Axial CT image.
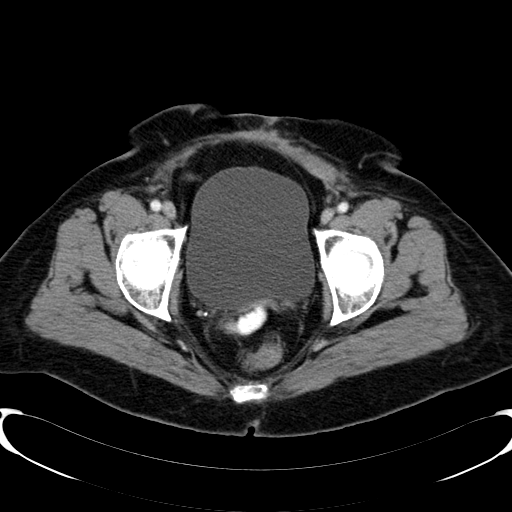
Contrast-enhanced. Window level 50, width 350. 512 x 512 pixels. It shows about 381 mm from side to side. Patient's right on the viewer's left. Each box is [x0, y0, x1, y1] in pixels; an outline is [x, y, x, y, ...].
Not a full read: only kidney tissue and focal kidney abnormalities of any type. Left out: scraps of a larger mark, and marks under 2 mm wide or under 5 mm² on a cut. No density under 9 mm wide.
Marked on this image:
The slice lies below the level of the kidneys, by roughly 15 cm; no kidney tissue is cut.